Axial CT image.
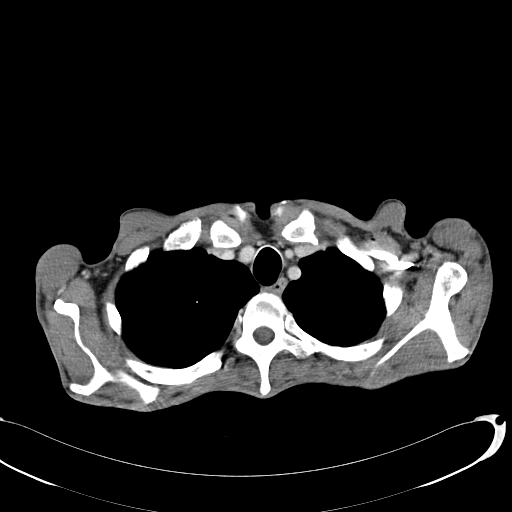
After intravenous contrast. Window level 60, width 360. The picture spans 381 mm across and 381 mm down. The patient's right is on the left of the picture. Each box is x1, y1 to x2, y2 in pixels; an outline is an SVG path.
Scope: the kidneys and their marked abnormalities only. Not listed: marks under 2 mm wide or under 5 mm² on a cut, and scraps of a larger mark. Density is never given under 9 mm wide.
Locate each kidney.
This slice is roughly 29 cm above the level of the kidney and shows no kidney.
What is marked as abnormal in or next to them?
None.